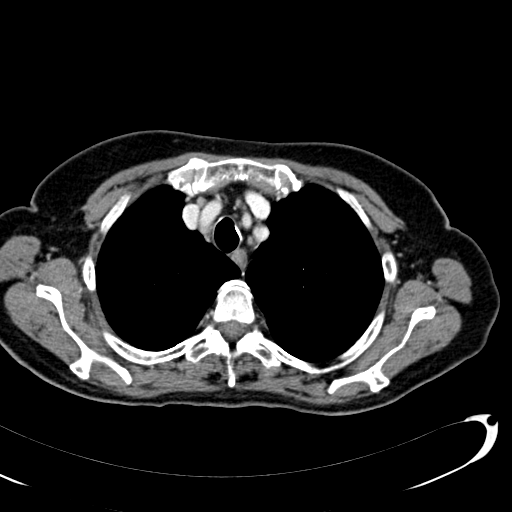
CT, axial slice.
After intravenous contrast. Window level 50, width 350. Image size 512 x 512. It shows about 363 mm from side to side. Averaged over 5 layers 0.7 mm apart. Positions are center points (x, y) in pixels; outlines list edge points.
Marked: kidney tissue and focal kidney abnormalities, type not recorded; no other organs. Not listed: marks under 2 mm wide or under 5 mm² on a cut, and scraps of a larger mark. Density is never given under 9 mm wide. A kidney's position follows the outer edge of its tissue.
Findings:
This slice is roughly 22 cm above the level of the kidneys and shows no kidney.